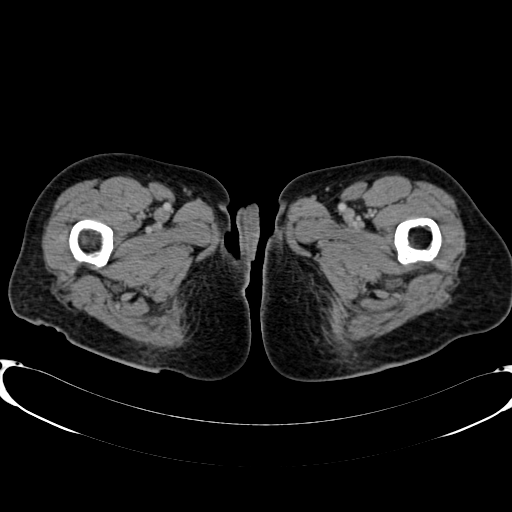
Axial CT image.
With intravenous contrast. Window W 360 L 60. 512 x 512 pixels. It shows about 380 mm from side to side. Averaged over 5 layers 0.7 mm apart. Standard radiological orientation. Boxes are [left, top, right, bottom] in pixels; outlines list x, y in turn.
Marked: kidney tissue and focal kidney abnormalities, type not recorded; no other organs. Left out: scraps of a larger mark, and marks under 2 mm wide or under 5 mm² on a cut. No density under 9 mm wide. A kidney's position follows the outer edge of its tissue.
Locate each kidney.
No kidney is on this slice, which lies about 23 cm below the level of the kidneys.
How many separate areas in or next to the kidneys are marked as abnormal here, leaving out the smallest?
None.